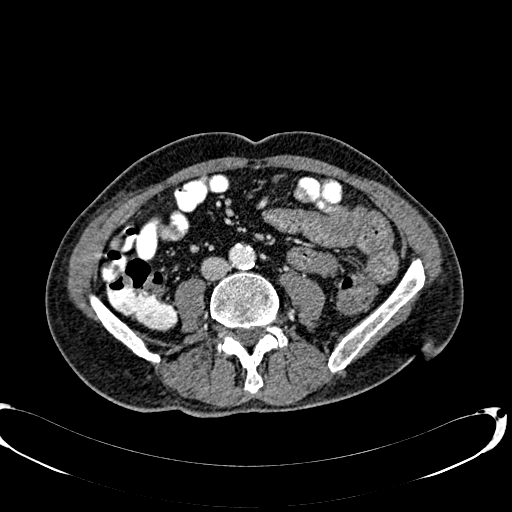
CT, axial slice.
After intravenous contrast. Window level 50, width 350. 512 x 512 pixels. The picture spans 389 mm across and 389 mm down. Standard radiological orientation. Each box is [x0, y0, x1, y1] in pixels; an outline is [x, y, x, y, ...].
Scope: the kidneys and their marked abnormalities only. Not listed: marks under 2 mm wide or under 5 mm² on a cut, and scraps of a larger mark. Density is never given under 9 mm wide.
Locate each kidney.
This slice is less than 3 cm below the level of the kidney and shows no kidney.
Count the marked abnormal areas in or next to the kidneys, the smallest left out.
None.